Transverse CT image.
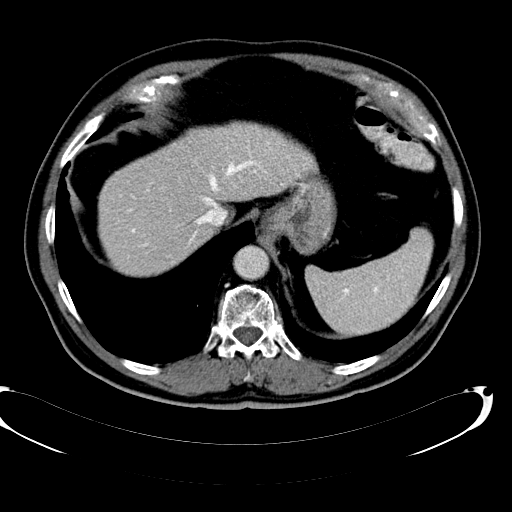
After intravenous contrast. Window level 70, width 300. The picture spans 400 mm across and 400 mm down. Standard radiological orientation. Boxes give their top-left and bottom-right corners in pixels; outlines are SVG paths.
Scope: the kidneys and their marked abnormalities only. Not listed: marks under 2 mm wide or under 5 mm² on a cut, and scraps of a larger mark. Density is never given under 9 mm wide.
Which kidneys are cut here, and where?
The slice lies above the level of the kidney, by about 5 cm; no kidney tissue is cut.
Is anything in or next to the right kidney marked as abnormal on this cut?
No.
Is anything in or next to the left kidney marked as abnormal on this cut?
No.